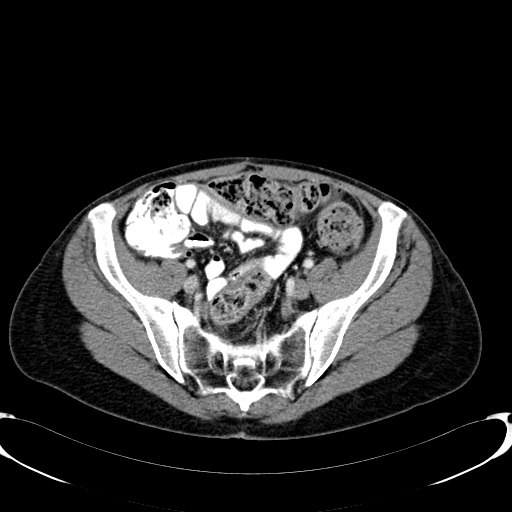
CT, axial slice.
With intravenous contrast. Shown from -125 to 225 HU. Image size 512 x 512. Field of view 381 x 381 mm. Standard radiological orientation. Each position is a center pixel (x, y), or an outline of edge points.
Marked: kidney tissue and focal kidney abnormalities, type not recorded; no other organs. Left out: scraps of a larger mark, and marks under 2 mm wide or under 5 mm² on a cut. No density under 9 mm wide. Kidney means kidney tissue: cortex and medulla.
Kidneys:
This slice is about 10 cm below the level of the kidneys and shows no kidney.